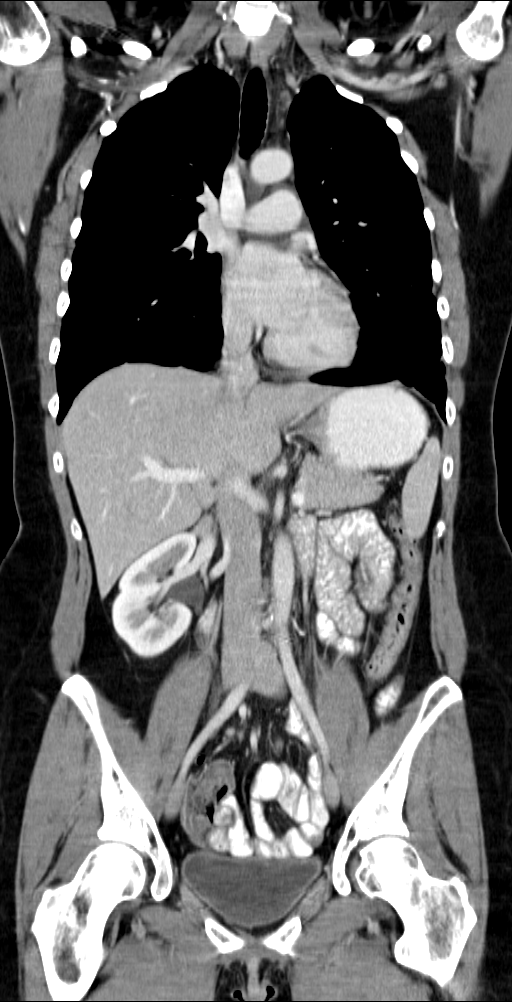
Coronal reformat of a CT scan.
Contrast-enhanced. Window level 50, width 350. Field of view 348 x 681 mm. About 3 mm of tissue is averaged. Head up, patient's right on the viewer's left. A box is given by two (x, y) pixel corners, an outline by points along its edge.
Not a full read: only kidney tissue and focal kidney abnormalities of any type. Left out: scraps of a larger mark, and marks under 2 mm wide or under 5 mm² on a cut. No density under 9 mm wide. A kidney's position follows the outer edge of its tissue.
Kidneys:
Right kidney tissue: (110, 531)-(198, 658). No left kidney on this image.
No focal abnormality is recorded in the right kidney on this cut.